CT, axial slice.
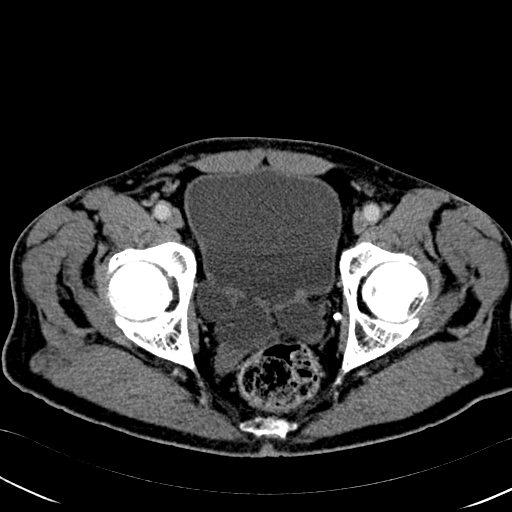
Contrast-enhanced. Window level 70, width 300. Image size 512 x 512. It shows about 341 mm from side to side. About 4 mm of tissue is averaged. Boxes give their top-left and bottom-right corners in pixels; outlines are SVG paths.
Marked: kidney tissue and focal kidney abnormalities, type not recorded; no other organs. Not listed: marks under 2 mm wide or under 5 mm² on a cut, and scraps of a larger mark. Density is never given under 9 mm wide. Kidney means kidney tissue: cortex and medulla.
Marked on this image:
The slice lies below the level of the kidneys, by roughly 17 cm; no kidney tissue is cut.